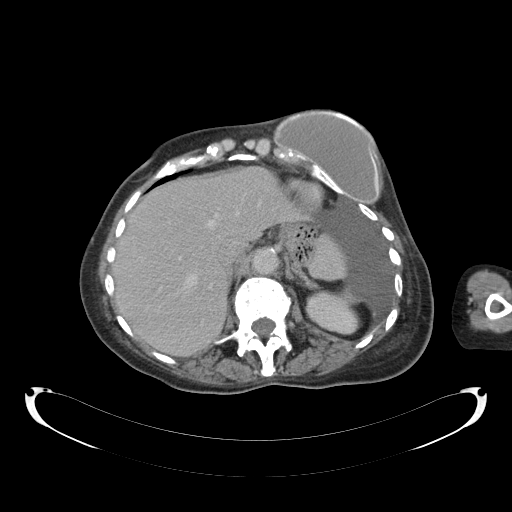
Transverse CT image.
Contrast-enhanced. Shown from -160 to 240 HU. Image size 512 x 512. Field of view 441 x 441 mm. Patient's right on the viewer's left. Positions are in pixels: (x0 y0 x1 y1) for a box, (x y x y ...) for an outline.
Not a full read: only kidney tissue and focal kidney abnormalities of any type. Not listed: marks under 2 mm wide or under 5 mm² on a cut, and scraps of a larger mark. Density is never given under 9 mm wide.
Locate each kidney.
The right kidney is not seen on this cut. Left kidney tissue: outline (321 292 331 293 336 297 342 299 356 314 359 320 359 327 354 333 339 334 334 331 329 331 309 319 306 309 307 300 314 294), cut through its upper pole.
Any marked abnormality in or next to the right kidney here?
No.
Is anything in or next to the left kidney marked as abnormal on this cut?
None to list on this cut.